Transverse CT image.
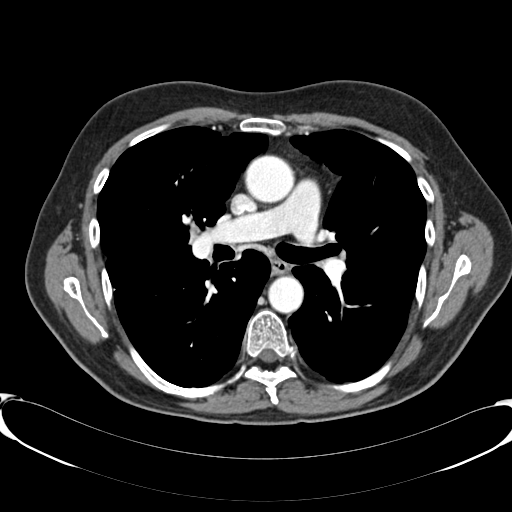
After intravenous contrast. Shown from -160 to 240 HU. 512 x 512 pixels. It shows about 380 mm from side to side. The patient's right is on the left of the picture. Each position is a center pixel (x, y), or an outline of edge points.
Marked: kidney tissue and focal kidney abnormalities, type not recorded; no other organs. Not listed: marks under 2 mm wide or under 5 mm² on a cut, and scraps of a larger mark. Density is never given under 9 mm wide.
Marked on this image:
The slice lies above the level of the kidneys, by roughly 19 cm; no kidney tissue is cut.